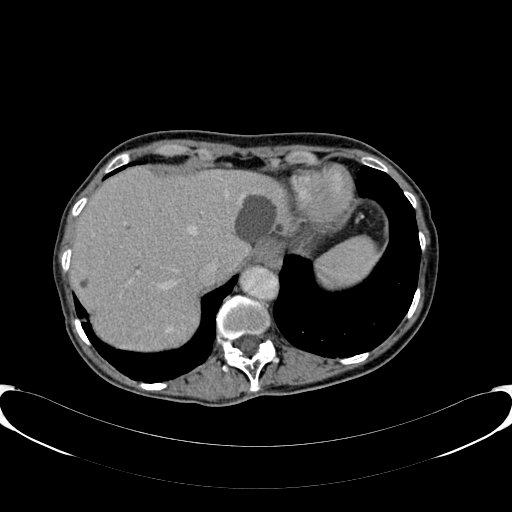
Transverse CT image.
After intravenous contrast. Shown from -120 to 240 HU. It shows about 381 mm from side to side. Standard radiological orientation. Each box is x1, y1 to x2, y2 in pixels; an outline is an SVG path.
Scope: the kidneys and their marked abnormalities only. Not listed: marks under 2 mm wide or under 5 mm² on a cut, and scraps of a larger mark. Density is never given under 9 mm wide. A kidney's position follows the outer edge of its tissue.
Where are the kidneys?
The slice lies above the level of the kidneys, by about 3 cm; no kidney tissue is cut.
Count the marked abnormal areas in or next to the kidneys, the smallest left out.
None.